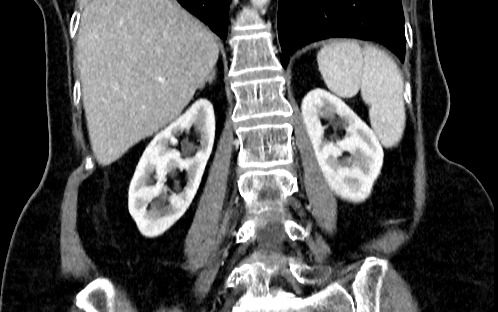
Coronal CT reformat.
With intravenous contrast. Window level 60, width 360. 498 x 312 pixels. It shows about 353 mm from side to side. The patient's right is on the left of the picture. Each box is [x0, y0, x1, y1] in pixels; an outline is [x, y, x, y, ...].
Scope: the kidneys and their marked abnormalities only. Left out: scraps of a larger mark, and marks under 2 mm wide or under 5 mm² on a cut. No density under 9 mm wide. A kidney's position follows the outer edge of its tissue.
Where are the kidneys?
Right kidney [126, 96, 217, 239]. Left kidney tissue: [300, 86, 385, 203].
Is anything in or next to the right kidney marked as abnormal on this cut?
No. The right kidney shows no marked abnormality here.
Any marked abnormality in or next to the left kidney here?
No. No abnormality is recorded in the left kidney on this cut.